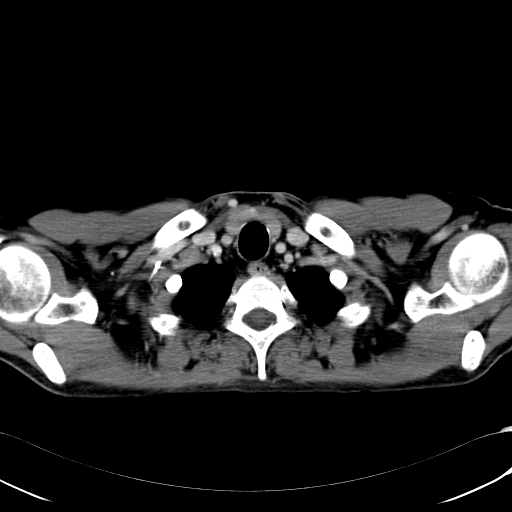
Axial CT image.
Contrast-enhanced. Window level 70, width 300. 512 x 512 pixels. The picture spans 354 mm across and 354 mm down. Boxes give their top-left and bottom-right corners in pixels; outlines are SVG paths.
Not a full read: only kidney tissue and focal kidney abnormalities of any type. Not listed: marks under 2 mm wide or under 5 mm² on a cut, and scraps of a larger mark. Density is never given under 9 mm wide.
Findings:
The slice lies above the level of the kidneys, by roughly 29 cm; no kidney tissue is cut.